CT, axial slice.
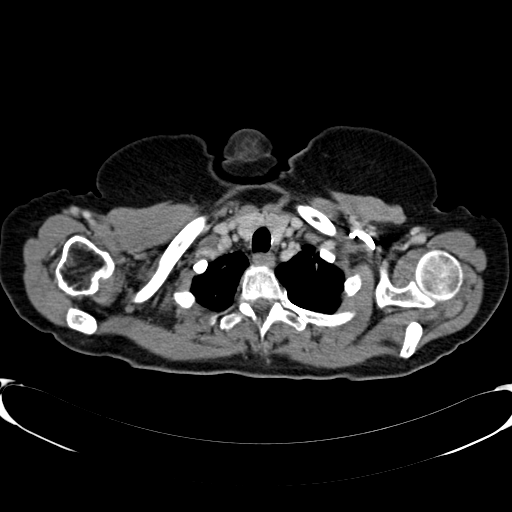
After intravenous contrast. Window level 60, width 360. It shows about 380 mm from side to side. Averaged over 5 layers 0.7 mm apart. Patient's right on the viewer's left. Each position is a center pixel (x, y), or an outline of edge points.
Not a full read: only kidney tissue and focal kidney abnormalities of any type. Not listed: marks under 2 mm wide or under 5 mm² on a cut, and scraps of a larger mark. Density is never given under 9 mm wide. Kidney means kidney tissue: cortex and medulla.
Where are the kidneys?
The slice lies above the level of the kidneys, by roughly 19 cm; no kidney tissue is cut.
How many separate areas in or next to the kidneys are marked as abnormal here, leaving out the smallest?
None.